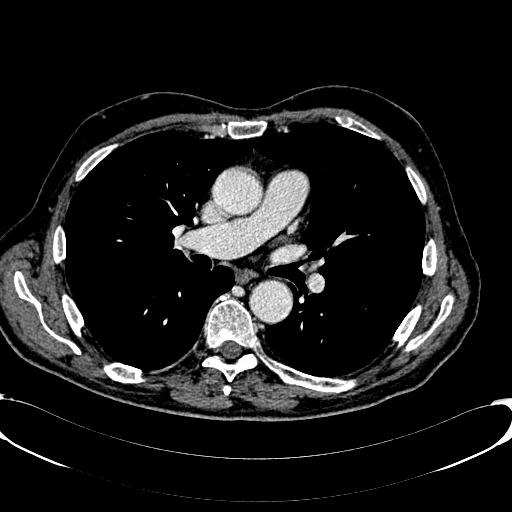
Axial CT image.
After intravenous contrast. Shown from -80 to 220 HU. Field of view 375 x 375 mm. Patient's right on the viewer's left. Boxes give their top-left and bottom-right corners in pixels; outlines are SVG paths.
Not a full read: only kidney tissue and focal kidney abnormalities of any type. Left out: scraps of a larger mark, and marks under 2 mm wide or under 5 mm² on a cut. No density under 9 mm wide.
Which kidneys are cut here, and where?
This slice is roughly 15 cm above the level of the kidneys and shows no kidney.
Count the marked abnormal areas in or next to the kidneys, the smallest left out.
None.